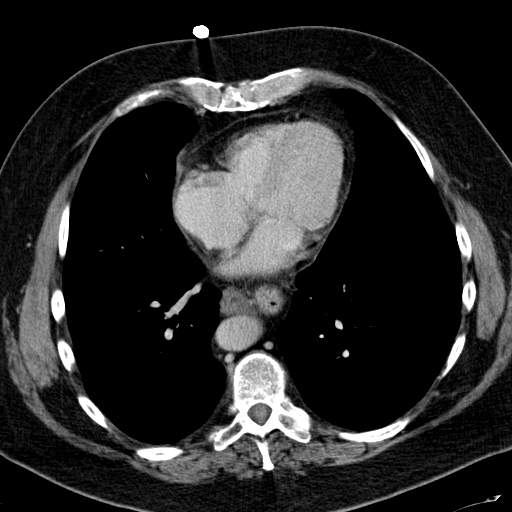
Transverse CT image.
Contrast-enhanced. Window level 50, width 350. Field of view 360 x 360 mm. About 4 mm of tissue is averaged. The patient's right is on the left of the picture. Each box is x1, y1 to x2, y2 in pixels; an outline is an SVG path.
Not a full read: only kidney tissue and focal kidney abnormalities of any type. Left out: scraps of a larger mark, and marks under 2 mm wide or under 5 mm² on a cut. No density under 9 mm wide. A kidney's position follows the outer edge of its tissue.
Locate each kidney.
This slice is roughly 10 cm above the level of the kidneys and shows no kidney.
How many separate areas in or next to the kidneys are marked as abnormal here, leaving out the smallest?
None.